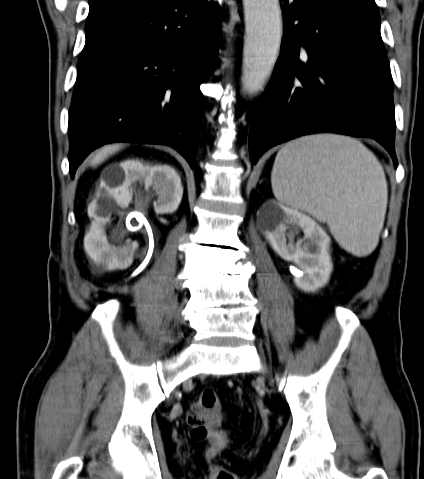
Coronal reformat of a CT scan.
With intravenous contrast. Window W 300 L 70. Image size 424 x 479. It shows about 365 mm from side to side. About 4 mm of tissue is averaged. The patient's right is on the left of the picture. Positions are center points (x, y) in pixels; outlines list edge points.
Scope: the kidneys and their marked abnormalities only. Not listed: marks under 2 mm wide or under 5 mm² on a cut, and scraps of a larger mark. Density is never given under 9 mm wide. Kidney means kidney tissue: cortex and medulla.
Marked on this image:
Right kidney tissue: in two parts, outline (93, 190) (97, 190) (100, 193) (96, 200) (98, 204) (98, 216) (106, 218) (111, 214) (112, 215) (109, 225) (106, 228) (106, 234) (109, 243) (111, 245) (121, 246) (126, 242) (127, 239) (135, 240) (138, 243) (133, 264) (122, 270) (107, 271) (105, 265) (99, 262) (94, 263) (84, 249) (85, 248) (83, 245) (83, 239) (85, 232) (90, 222) (96, 220) (94, 216) (88, 216) (88, 208) (93, 196) and outline (133, 158) (142, 158) (155, 164) (169, 164) (176, 169) (182, 180) (183, 195) (181, 202) (175, 212) (171, 214) (158, 214) (156, 212) (155, 200) (157, 194) (151, 188) (147, 188) (143, 180) (140, 180) (128, 187) (128, 188) (132, 192) (132, 197) (127, 205) (128, 207) (124, 209) (120, 209) (114, 196) (109, 195) (108, 192) (101, 187) (101, 184) (97, 183) (102, 178) (105, 182) (105, 185) (109, 188) (115, 188) (120, 186) (125, 181) (126, 178) (124, 169) (120, 165) (120, 162) (122, 160) (128, 160). Left kidney tissue: outline (279, 202) (283, 202) (310, 216) (330, 236) (330, 255) (335, 267) (329, 283) (319, 291) (313, 293) (305, 293) (299, 290) (293, 283) (294, 275) (301, 272) (298, 267) (294, 263) (283, 259) (281, 256) (274, 252) (264, 241) (261, 234) (259, 233) (259, 230) (271, 232) (286, 220) (285, 216) (278, 205).
- The right kidney has a lesion of 21 by 14 mm, lateral part, at center (97, 267); mean about 10 HU, lower than the kidney tissue beside it (about 105 HU).
- 5 by 5 mm lesion of the right kidney, lateral part, at center (93, 218).
- The right kidney has a lesion of 32 by 21 mm, lateral part, outline (95, 183) (101, 183) (101, 186) (103, 188) (105, 188) (110, 195) (114, 195) (117, 203) (120, 206) (119, 211) (111, 214) (108, 218) (98, 217) (97, 215) (97, 201) (96, 199) (99, 196) (100, 194) (95, 190) (94, 188); about 15 HU inside, hypodense to the adjacent parenchyma (110 HU).
- Lesion of the right kidney, 24 by 21 mm, at center (113, 175); average density 5 HU, near water density, darker than the nearby kidney tissue (about 115 HU).
- 31 by 25 mm lesion of the left kidney, medial upper pole, at center (271, 215); average density 5 HU, close to water in density.
- Left renal lesion, at center (314, 250); seen only at its margin on this cut.